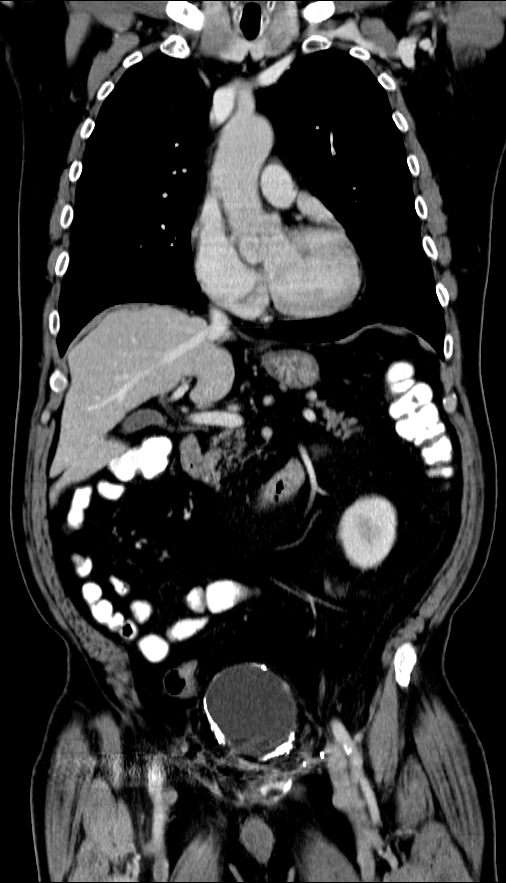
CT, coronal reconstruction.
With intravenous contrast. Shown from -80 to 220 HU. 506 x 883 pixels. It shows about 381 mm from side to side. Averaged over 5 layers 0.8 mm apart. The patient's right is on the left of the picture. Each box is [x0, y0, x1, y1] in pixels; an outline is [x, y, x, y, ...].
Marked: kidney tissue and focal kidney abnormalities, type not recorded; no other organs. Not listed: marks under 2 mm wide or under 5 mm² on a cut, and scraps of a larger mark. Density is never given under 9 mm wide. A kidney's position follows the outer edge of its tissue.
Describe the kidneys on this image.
The right kidney is not seen on this cut. Left kidney tissue: outline [367, 495, 381, 496, 387, 499, 392, 504, 396, 510, 397, 527, 396, 539, 387, 557, 376, 567, 363, 571, 353, 565, 347, 558, 339, 539, 339, 526, 344, 512, 347, 508, 357, 499].
No focal abnormality is recorded in the left kidney on this cut.